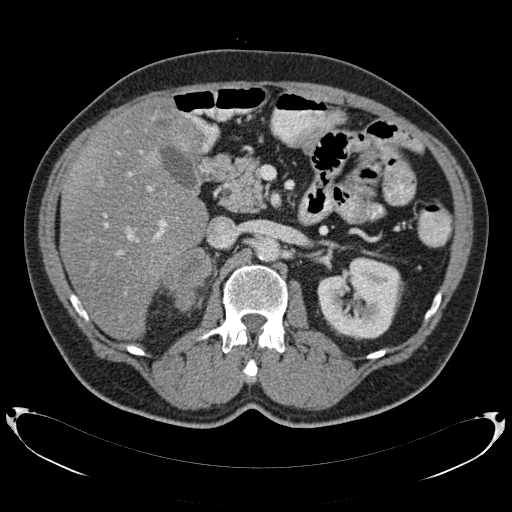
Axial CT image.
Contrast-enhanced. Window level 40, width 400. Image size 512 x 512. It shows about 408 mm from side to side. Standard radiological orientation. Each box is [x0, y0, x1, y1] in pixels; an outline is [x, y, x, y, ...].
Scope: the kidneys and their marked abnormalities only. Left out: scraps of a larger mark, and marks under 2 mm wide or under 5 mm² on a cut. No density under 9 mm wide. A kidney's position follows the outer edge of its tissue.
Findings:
The right kidney is not seen on this cut. Left kidney tissue: outline [353, 259, 355, 261, 357, 260, 355, 259, 371, 259, 373, 262, 384, 264, 393, 269, 399, 278, 400, 291, 397, 302, 394, 307, 395, 312, 390, 324, 387, 329, 384, 330, 382, 333, 370, 338, 355, 337, 340, 331, 324, 314, 319, 299, 318, 288, 319, 285, 323, 282, 323, 280, 327, 280, 328, 278, 343, 278, 343, 292, 342, 291, 340, 295, 341, 303, 343, 307, 353, 316, 358, 315, 363, 310, 364, 303, 359, 297, 355, 288, 352, 286, 350, 278, 350, 265].
The left kidney shows no marked abnormality here.